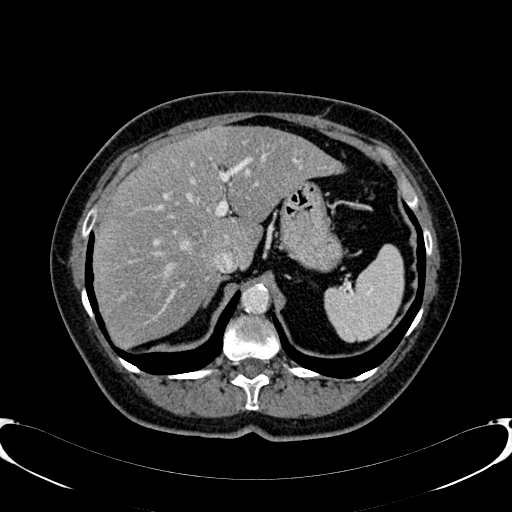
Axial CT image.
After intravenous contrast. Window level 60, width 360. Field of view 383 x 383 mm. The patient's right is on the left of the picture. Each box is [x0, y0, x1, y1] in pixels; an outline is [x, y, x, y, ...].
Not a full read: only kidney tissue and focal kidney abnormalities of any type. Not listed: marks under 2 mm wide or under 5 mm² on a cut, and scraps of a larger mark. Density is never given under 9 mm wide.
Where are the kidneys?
No kidney is on this slice, which lies less than 3 cm above the level of the kidneys.
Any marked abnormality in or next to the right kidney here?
No.
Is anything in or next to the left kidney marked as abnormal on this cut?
No.